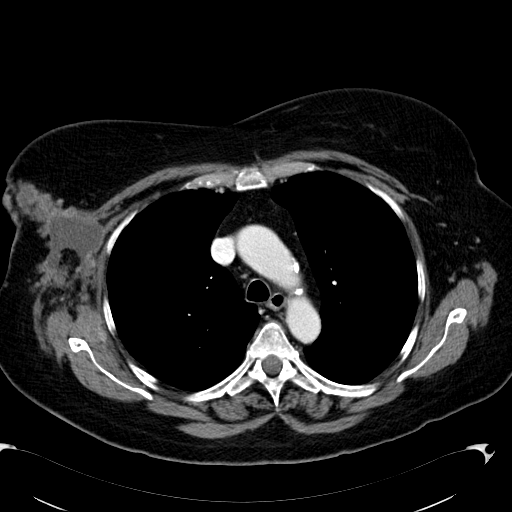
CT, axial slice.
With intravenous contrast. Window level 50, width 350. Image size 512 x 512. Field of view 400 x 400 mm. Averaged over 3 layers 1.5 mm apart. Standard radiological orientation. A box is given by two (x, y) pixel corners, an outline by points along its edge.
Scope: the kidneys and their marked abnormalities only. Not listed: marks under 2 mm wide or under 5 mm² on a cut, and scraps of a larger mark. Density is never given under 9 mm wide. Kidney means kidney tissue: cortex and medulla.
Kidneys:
This slice is roughly 17 cm above the level of the kidneys and shows no kidney.